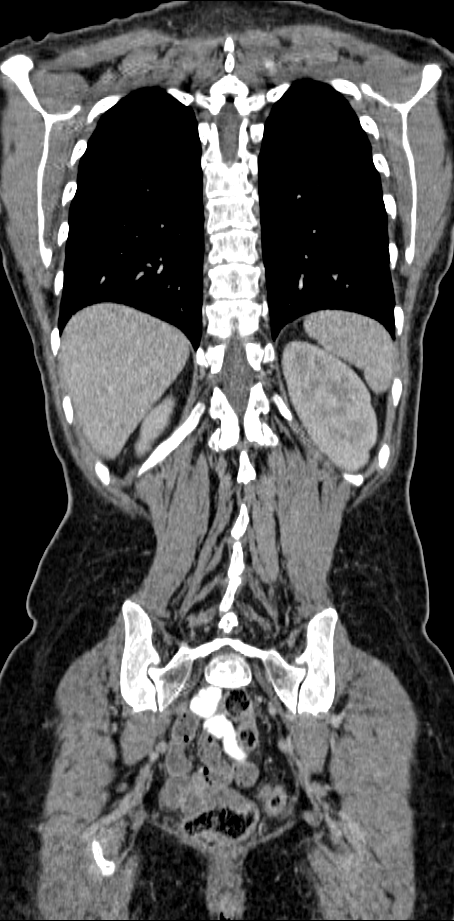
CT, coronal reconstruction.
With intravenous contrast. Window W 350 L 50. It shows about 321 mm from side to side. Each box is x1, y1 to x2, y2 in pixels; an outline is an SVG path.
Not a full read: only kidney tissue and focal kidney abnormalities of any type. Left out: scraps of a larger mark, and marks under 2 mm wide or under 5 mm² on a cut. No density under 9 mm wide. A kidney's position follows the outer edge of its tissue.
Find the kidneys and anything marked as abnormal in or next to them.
The right renal parenchyma is at x1=133 y1=395 x2=175 y2=458. Left kidney x1=281 y1=340 x2=380 y2=473.
No focal abnormality is marked in either kidney on this image.